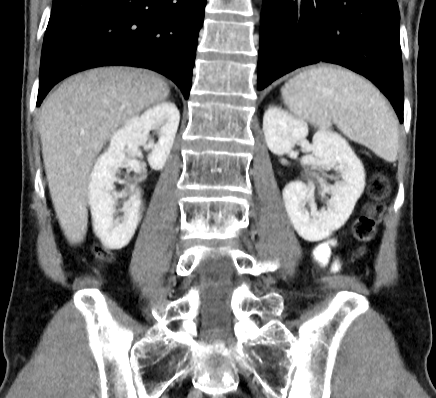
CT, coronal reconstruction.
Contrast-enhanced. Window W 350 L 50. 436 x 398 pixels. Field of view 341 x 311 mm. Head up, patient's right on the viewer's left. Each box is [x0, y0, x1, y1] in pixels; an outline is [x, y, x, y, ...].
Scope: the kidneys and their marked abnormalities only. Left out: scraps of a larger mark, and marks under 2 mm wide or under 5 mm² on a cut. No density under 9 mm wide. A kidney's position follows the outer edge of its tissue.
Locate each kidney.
The right renal parenchyma is at [85, 101, 182, 252]. Left kidney tissue: in two parts, outline [270, 110, 283, 110, 306, 124, 306, 134, 299, 141, 294, 143, 282, 155, 274, 154, 268, 147, 267, 141, 265, 139, 263, 117] and outline [320, 127, 337, 134, 349, 146, 358, 159, 364, 171, 364, 185, 363, 191, 358, 197, 350, 215, 343, 224, 338, 229, 332, 231, 327, 237, 318, 242, 311, 242, 300, 235, 296, 230, 296, 227, 288, 214, 282, 191, 288, 184, 292, 182, 302, 182, 305, 184, 305, 186, 311, 193, 312, 198, 304, 201, 307, 209, 311, 213, 319, 214, 326, 211, 329, 208, 329, 190, 336, 182, 342, 180, 343, 179, 337, 170, 325, 169, 318, 164, 315, 156, 312, 153, 313, 135, 315, 131].
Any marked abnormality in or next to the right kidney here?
No. The right kidney shows no marked focal lesion here.
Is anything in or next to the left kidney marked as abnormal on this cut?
No. The left kidney shows no marked focal lesion here.